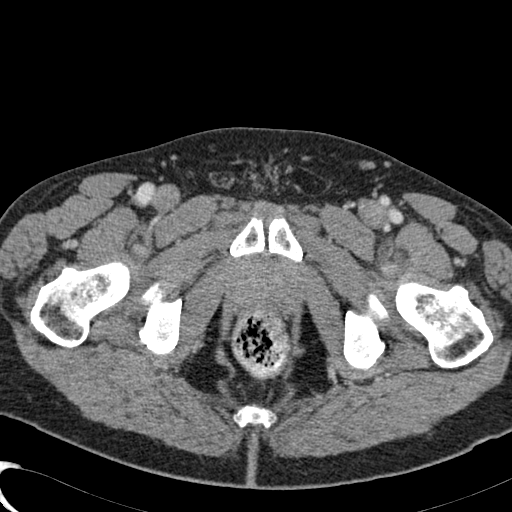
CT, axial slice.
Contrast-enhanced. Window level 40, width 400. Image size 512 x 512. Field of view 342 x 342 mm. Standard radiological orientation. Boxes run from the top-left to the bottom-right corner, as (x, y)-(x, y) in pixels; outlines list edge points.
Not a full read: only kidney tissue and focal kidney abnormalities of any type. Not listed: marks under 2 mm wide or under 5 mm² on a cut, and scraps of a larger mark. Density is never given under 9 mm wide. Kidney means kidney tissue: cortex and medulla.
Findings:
The slice lies below the level of the kidneys, by about 18 cm; no kidney tissue is cut.